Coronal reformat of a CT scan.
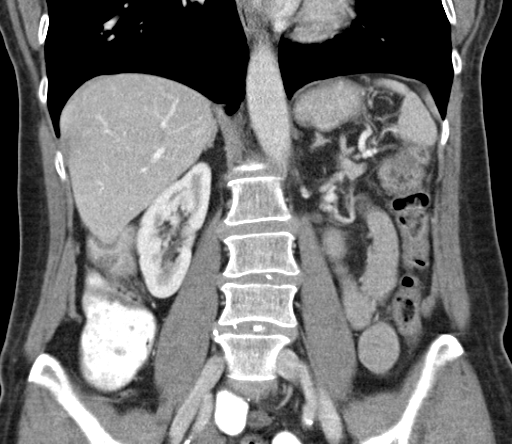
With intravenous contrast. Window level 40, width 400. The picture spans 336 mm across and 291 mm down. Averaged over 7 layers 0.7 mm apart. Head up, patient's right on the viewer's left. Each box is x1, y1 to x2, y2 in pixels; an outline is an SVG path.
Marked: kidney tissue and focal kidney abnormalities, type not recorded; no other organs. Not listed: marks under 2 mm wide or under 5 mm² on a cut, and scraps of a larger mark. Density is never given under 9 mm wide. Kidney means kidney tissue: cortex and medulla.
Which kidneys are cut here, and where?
Right kidney x1=134 y1=160 x2=213 y2=301. No left kidney on this image.
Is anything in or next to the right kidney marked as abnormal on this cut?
No. No focal abnormality is recorded in the right kidney on this cut.
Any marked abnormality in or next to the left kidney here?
No.